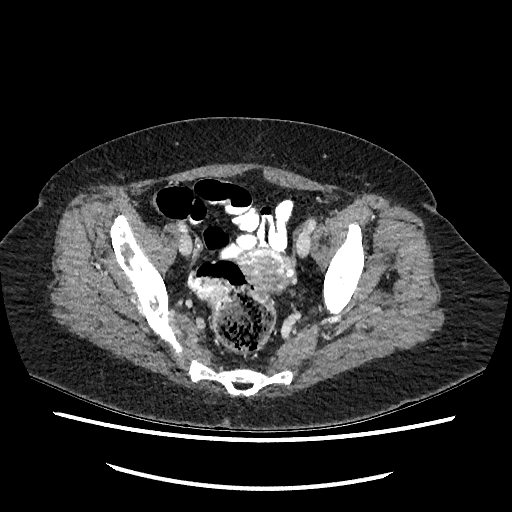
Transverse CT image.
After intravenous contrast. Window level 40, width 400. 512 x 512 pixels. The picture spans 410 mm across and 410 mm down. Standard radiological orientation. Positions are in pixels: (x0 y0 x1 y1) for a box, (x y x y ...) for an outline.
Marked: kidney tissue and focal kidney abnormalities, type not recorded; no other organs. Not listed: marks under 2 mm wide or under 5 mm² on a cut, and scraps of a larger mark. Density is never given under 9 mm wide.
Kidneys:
This slice is about 8 cm below the level of the kidneys and shows no kidney.